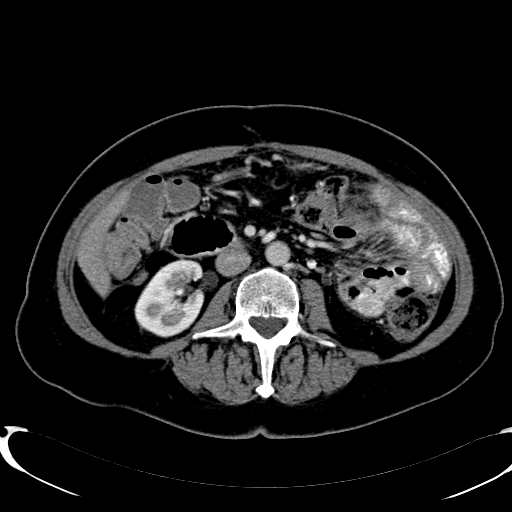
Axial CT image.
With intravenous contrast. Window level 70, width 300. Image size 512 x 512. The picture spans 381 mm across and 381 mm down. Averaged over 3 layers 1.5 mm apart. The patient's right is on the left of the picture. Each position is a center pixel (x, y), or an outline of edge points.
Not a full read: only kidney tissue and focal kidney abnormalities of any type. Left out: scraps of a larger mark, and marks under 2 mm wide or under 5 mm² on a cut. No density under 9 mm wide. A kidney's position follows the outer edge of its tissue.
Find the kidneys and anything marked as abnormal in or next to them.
Right kidney tissue: outline (179, 261) (191, 261) (198, 263) (203, 273) (202, 278) (188, 282) (184, 287) (183, 296) (177, 297) (176, 298) (181, 302) (184, 302) (188, 299) (189, 296) (191, 296) (200, 290) (203, 293) (202, 308) (200, 309) (198, 317) (195, 319) (194, 323) (190, 325) (187, 329) (185, 329) (183, 332) (181, 332) (179, 335) (155, 335) (154, 333) (146, 331) (145, 329) (141, 328) (141, 326) (138, 324) (136, 318) (137, 301) (146, 286) (152, 280) (152, 278) (163, 267) (168, 265) (169, 263). No left kidney on this image.
No focal lesion is recorded in the right kidney on this cut.